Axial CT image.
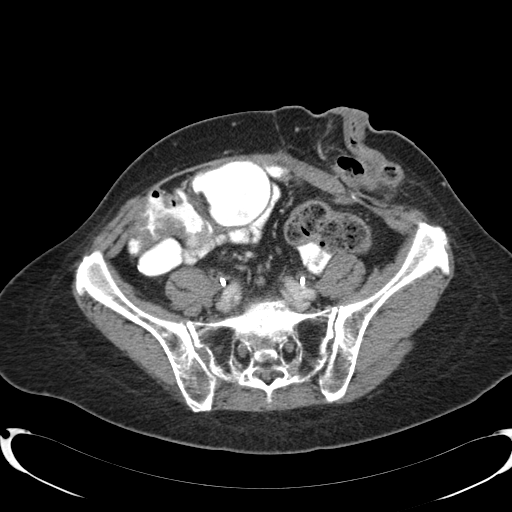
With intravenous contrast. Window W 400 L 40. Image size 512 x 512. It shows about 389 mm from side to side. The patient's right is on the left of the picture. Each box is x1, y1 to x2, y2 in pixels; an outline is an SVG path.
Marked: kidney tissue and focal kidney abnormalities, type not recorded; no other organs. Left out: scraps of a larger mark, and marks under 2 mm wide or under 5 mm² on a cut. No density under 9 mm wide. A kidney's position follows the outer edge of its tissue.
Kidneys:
The slice lies below the level of the kidneys, by about 8 cm; no kidney tissue is cut.